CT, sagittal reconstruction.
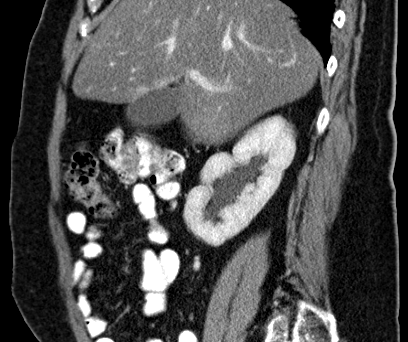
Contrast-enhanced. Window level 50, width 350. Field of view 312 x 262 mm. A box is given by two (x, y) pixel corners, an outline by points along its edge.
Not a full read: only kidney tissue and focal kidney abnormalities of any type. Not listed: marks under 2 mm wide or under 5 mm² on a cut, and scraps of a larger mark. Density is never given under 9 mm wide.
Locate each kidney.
Right kidney tissue: outline (272, 117) (282, 117) (291, 126) (296, 146) (294, 156) (285, 169) (278, 187) (265, 206) (239, 233) (227, 239) (218, 246) (212, 246) (205, 243) (189, 229) (185, 221) (184, 211) (189, 194) (196, 186) (200, 184) (210, 184) (212, 186) (210, 195) (203, 209) (203, 215) (207, 221) (213, 224) (217, 224) (221, 220) (221, 215) (225, 209) (225, 206) (234, 204) (244, 193) (244, 190) (259, 178) (261, 170) (266, 161) (262, 155) (255, 156) (247, 162) (233, 165) (225, 173) (210, 182) (202, 181) (203, 168) (206, 163) (216, 154) (226, 153) (231, 156) (234, 152) (234, 147) (243, 136) (247, 134) (255, 126) (263, 123) (267, 119).
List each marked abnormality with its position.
None to list on this cut.